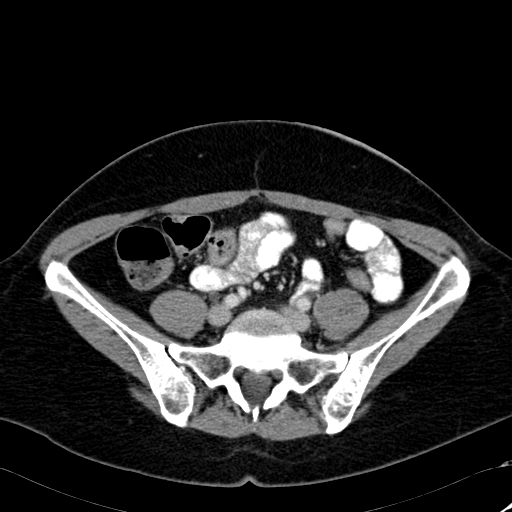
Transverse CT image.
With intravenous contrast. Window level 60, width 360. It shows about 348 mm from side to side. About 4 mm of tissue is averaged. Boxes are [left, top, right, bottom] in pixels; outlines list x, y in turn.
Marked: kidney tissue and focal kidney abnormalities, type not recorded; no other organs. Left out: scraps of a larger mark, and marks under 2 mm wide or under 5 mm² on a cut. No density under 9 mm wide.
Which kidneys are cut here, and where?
This slice is less than 3 cm below the level of the kidneys and shows no kidney.
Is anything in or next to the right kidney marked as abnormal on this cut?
No.
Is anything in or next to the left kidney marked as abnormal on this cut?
No.